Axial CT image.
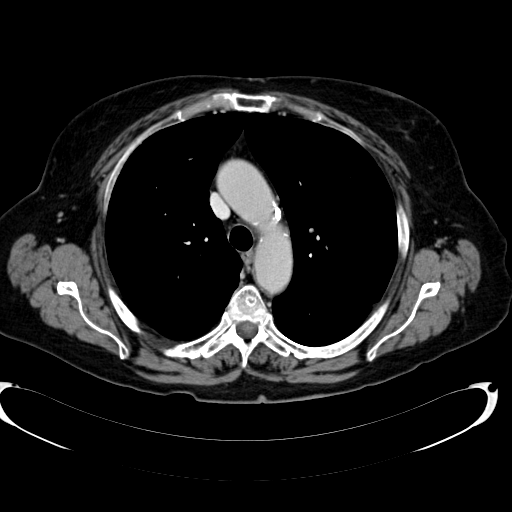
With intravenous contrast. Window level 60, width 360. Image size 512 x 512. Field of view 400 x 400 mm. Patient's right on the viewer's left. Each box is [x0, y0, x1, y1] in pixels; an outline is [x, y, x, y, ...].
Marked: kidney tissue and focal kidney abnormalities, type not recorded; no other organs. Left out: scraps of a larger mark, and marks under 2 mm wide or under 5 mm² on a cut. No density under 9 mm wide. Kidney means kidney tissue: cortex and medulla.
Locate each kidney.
No kidney is on this slice, which lies roughly 21 cm above the level of the kidneys.
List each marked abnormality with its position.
None.